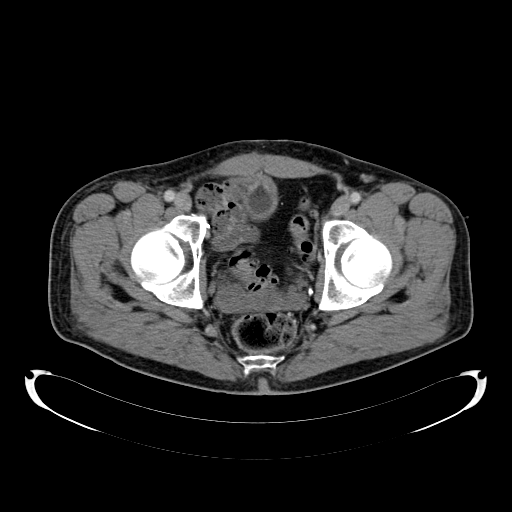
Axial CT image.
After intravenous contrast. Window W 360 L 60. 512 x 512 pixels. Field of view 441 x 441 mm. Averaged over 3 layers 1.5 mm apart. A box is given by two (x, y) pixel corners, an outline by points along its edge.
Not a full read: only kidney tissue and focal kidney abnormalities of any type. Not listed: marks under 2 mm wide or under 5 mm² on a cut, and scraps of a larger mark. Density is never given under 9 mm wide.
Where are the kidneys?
No kidney is on this slice, which lies about 14 cm below the level of the kidneys.
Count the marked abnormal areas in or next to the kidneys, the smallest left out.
None.